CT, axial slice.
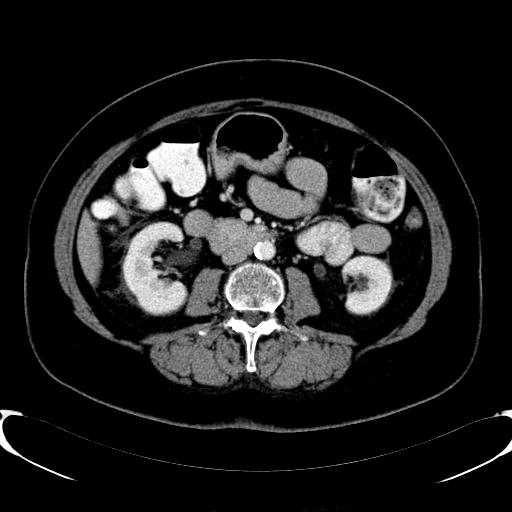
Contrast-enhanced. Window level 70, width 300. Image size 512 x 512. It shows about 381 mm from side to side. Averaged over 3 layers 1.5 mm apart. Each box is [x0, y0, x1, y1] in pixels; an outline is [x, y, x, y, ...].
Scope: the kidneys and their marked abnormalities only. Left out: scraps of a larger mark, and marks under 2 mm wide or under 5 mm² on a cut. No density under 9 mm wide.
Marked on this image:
Right kidney tissue: [121, 221, 187, 316]. Left kidney tissue: [341, 253, 394, 316], at the level of its lower third.
No lesion is recorded in the left kidney on this cut.